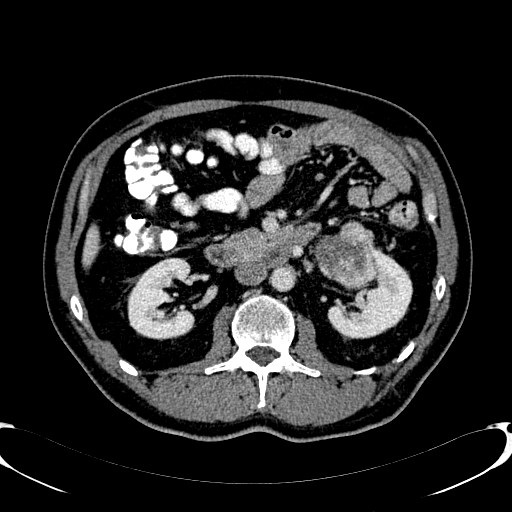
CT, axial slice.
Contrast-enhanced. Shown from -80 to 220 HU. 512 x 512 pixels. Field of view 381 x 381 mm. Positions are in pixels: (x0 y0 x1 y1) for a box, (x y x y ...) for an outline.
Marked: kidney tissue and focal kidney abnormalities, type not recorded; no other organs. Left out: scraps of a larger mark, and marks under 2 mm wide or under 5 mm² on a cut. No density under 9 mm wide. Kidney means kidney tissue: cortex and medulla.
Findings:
Right kidney tissue: outline (168 259 183 260 190 266 190 272 185 278 174 279 171 284 162 287 163 291 167 296 167 300 157 309 162 313 168 316 179 310 186 309 193 317 193 326 186 333 178 337 149 337 138 332 130 324 128 314 128 298 133 287 146 271 158 263), at the level of its middle third. Left kidney tissue: outline (379 250 393 259 410 277 412 283 412 296 407 310 403 317 395 326 376 335 368 338 351 338 344 336 339 333 328 321 329 308 330 306 342 306 342 309 348 314 355 314 359 310 359 308 357 306 361 301 365 301 368 298 370 293 368 292 376 286 376 283 371 280 376 275 377 272 377 261 380 253), at the level of its middle third.
The left kidney has a lesion of 5.1 x 4.8 cm, anteromedial part, outline (350 221 361 223 371 231 374 246 380 252 377 262 376 276 365 285 356 289 344 288 323 274 321 274 313 252 314 245 319 239 335 236 344 225); mean about 85 HU, darker than the nearby kidney tissue (about 140 HU).
No focal abnormality is marked in the right kidney on this image.